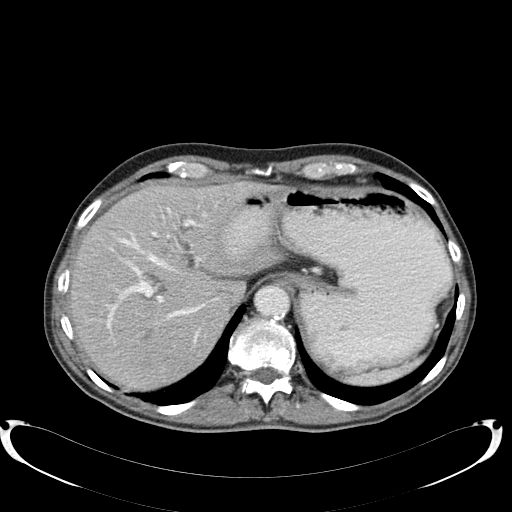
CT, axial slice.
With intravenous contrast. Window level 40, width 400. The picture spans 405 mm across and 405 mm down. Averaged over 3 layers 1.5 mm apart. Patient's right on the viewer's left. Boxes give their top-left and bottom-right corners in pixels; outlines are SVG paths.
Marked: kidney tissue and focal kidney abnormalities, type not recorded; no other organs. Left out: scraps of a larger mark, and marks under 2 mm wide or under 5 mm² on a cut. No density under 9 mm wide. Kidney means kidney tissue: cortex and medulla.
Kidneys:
No kidney is on this slice, which lies about 5 cm above the level of the kidney.